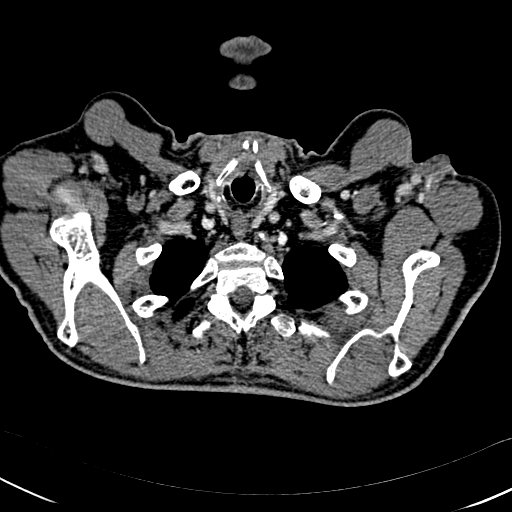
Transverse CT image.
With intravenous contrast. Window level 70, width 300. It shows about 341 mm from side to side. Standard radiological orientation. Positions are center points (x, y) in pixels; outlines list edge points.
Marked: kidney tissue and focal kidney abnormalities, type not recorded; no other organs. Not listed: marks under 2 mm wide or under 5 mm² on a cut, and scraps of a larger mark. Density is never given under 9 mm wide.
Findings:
No kidney is on this slice, which lies roughly 24 cm above the level of the kidneys.